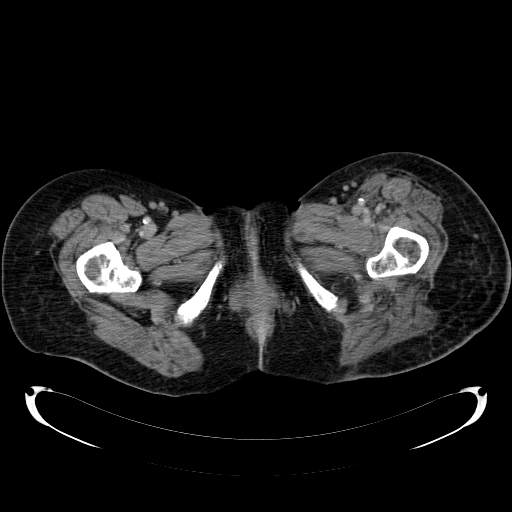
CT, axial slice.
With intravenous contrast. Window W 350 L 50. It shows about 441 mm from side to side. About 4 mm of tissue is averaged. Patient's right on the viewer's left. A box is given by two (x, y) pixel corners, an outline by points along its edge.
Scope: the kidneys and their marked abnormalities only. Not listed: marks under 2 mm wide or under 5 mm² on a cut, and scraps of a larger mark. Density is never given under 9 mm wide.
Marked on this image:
No kidney is on this slice, which lies roughly 18 cm below the level of the kidneys.